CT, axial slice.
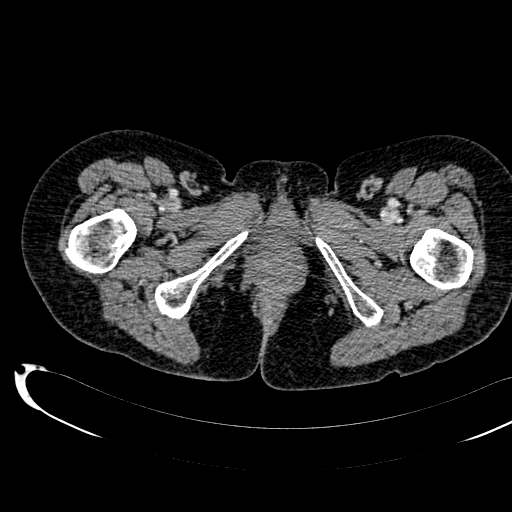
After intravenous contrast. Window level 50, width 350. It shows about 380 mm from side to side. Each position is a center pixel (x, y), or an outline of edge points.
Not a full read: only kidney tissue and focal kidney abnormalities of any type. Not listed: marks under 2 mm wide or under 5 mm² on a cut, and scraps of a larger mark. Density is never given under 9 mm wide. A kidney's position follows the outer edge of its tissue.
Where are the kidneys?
The slice lies below the level of the kidneys, by roughly 25 cm; no kidney tissue is cut.
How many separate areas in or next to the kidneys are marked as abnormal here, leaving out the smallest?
None.